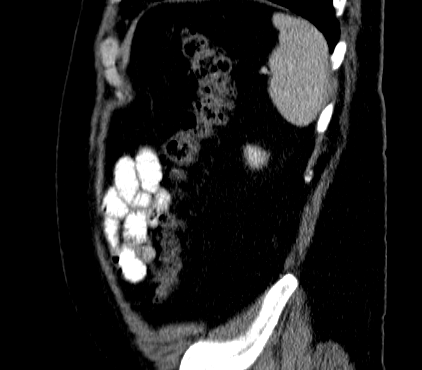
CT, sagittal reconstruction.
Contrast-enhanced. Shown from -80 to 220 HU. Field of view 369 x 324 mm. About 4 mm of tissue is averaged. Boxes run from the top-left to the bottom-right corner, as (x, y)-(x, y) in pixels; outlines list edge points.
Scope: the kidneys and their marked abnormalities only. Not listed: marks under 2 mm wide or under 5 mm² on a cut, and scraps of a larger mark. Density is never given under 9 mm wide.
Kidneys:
The left renal parenchyma is at (242, 145)-(269, 168).